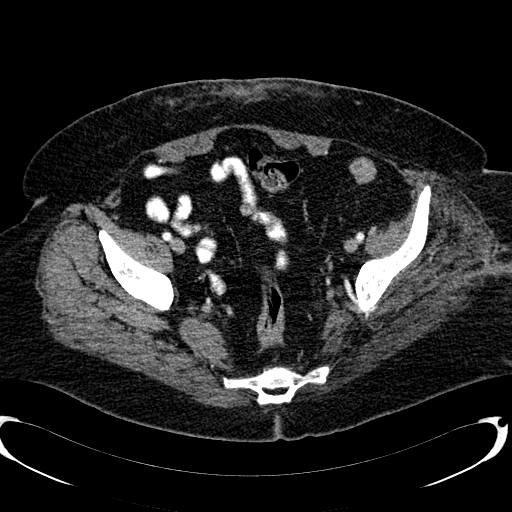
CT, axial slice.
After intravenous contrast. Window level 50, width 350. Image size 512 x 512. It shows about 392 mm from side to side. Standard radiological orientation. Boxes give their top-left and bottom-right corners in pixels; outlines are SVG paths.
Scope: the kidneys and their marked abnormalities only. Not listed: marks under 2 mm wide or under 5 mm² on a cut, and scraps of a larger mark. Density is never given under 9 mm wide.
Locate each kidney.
This slice is about 13 cm below the level of the kidneys and shows no kidney.
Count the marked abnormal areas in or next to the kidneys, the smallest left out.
None.